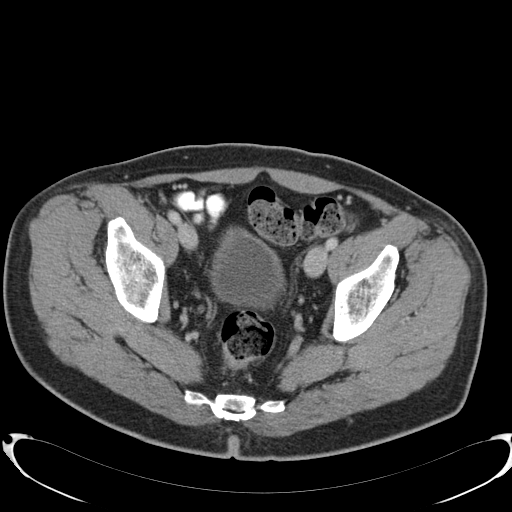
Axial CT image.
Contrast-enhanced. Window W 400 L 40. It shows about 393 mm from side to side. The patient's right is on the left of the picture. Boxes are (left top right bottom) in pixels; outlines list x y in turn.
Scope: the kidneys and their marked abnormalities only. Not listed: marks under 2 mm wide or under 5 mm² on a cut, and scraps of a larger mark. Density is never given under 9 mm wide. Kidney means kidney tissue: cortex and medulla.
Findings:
The slice lies below the level of the kidneys, by roughly 13 cm; no kidney tissue is cut.